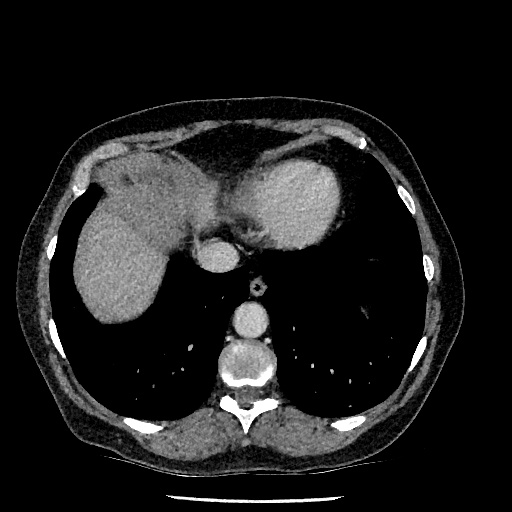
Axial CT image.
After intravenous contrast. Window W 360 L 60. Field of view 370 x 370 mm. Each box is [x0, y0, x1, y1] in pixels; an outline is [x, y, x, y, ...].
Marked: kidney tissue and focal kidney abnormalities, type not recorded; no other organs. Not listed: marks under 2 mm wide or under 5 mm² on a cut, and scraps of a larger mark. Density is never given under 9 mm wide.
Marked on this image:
This slice is about 5 cm above the level of the kidneys and shows no kidney.